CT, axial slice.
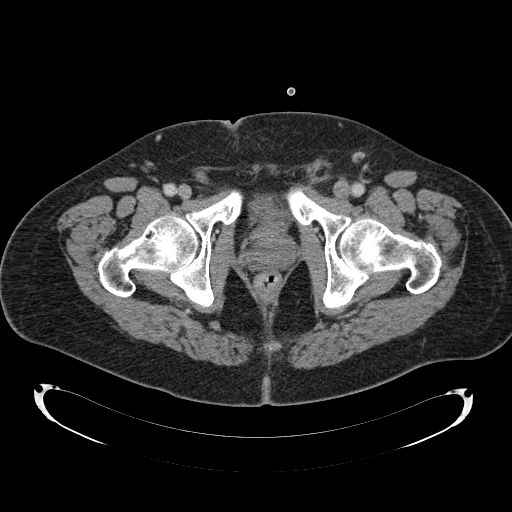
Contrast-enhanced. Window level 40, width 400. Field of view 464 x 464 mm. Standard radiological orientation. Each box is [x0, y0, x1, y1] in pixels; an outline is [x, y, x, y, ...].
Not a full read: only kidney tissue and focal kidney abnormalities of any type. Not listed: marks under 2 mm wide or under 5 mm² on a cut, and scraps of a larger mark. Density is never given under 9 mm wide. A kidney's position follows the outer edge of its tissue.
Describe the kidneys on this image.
This slice is about 20 cm below the level of the kidneys and shows no kidney.